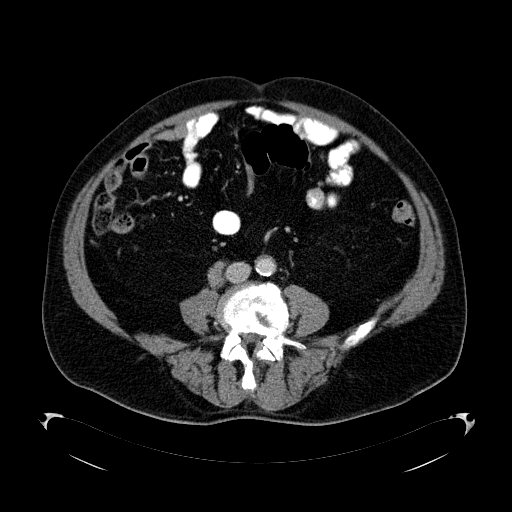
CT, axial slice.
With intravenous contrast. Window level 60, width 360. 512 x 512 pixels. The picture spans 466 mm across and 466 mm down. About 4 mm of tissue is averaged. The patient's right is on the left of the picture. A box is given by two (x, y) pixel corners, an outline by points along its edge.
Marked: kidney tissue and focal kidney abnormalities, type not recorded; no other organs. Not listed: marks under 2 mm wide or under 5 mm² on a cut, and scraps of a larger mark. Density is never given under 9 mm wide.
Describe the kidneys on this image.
This slice is roughly 4 cm below the level of the kidneys and shows no kidney.